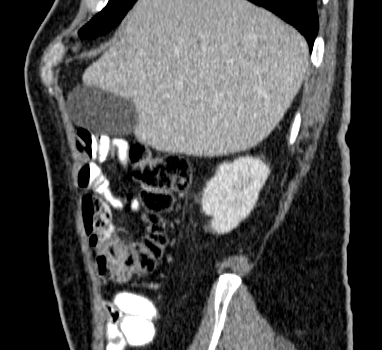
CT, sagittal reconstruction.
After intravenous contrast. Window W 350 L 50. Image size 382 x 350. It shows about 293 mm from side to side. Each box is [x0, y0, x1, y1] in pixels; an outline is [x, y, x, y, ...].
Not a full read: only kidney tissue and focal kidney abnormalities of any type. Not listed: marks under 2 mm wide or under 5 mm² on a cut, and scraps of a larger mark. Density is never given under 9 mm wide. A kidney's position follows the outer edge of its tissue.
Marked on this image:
Right kidney [201, 156, 270, 235].
The right kidney shows no marked abnormality here.